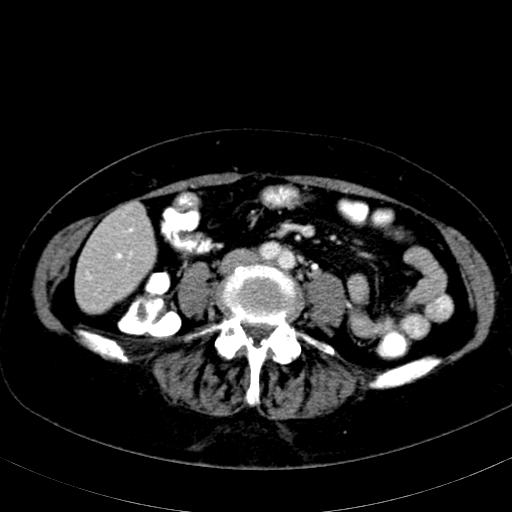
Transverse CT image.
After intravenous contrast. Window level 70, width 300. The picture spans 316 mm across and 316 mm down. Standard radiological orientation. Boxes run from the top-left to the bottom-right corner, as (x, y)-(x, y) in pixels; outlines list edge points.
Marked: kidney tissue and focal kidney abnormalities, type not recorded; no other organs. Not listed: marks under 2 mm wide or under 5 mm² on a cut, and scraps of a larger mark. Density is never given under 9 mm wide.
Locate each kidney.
No kidney is on this slice, which lies about 3 cm below the level of the kidneys.
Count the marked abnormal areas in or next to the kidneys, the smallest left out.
None.